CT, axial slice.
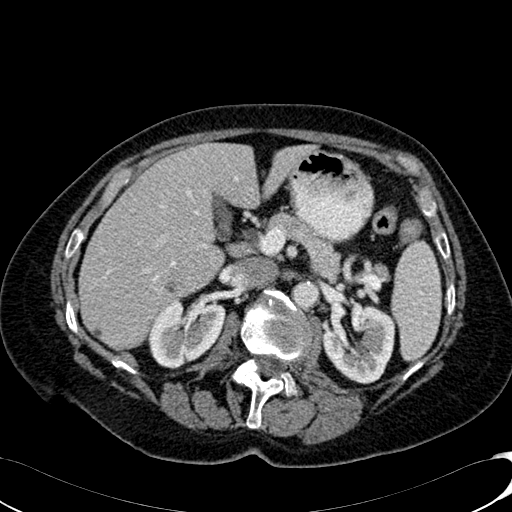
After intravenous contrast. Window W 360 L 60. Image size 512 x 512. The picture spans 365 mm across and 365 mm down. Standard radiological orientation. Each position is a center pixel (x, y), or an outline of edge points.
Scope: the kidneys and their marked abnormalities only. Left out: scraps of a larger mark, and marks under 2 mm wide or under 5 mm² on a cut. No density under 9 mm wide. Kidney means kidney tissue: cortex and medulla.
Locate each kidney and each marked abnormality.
Right kidney tissue: outline (177, 300) (182, 304) (183, 316) (184, 316) (192, 307) (209, 306) (210, 304) (216, 304) (217, 306) (223, 307) (226, 317) (224, 318) (223, 327) (220, 331) (219, 337) (216, 339) (216, 341) (209, 349) (207, 349) (201, 356) (199, 356) (194, 361) (188, 362) (184, 354) (183, 356) (185, 362) (184, 365) (179, 366) (178, 368) (170, 368) (168, 366) (161, 365) (154, 358) (150, 348) (150, 335) (151, 330) (153, 329) (154, 321) (156, 320) (157, 316) (164, 309) (164, 307) (166, 307) (168, 304) (176, 302). Left kidney tissue: outline (366, 307) (372, 307) (373, 309) (382, 311) (391, 318) (394, 324) (394, 342) (393, 351) (391, 352) (389, 362) (387, 363) (383, 375) (380, 377) (380, 379) (372, 383) (359, 383) (342, 375) (335, 368) (334, 364) (331, 362) (327, 354) (325, 353) (323, 335) (324, 332) (327, 330) (344, 330) (349, 347) (357, 348) (358, 345) (361, 344) (363, 337) (362, 313).
[{"finding": "focal lesion", "kidney": "right", "site": "posterior part", "size": "0.6 x 0.3 cm", "location": "center (185, 358)"}]
The left kidney shows no marked focal lesion here.